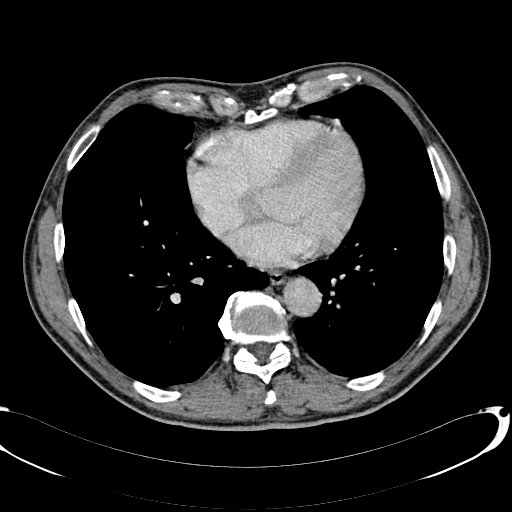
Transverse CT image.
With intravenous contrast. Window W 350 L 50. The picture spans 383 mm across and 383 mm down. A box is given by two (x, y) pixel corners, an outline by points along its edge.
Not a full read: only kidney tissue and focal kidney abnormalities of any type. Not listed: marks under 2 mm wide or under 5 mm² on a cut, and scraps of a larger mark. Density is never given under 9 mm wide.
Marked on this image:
No kidney is on this slice, which lies about 10 cm above the level of the kidneys.